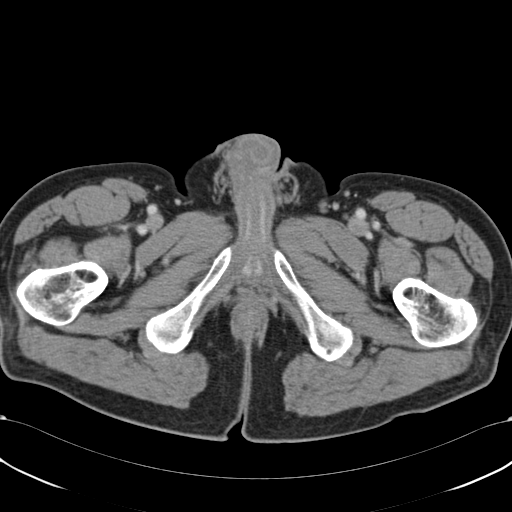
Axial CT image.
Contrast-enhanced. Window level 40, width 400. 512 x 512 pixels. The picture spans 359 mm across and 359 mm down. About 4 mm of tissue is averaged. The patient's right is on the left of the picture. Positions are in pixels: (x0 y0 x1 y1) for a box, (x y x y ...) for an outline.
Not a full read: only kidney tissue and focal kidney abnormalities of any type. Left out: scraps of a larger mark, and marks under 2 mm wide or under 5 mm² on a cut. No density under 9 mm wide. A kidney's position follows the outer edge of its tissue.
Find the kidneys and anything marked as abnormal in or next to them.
This slice is roughly 21 cm below the level of the kidneys and shows no kidney.